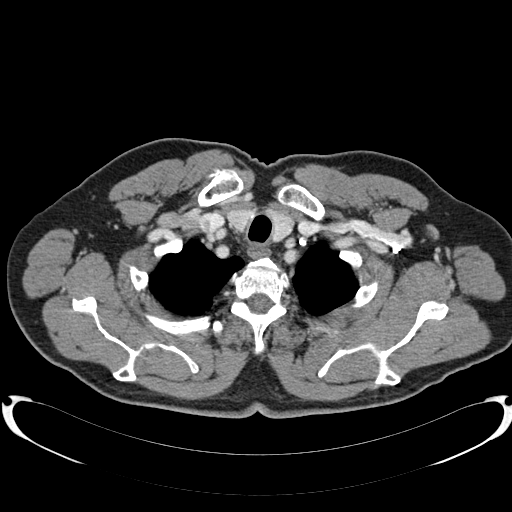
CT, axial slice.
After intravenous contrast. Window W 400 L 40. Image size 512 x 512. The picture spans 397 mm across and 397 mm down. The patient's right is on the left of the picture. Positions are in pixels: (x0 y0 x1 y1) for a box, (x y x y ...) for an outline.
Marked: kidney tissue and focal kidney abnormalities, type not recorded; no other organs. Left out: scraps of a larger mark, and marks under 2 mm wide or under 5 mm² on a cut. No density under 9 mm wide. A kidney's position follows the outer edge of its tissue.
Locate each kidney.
This slice is roughly 26 cm above the level of the kidneys and shows no kidney.
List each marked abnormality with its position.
None.